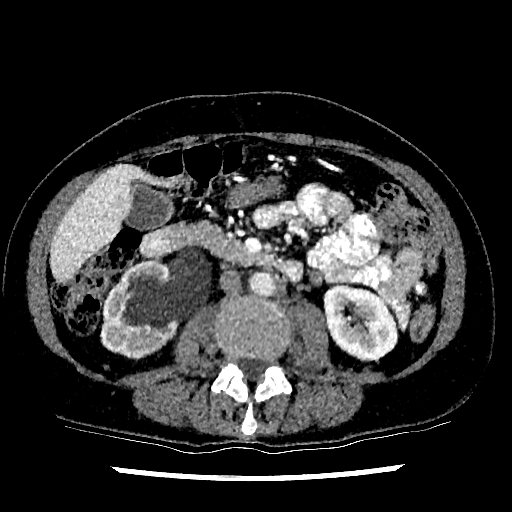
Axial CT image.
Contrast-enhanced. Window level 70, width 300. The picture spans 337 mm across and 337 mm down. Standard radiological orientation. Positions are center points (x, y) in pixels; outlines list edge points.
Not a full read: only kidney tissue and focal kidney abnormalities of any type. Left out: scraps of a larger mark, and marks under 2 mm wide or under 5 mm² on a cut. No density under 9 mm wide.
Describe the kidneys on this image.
Right kidney tissue: outline (149, 261) (153, 261) (154, 263) (163, 264) (169, 269) (169, 283) (146, 280) (139, 281) (137, 284) (133, 284) (126, 291) (126, 295) (129, 298) (128, 304) (126, 305) (125, 317) (128, 319) (129, 324) (133, 327) (145, 327) (146, 325) (150, 325) (151, 327) (160, 327) (161, 325) (166, 324) (170, 321) (176, 321) (178, 328) (176, 329) (175, 337) (163, 349) (156, 352) (155, 354) (151, 354) (150, 356) (144, 357) (143, 359) (134, 360) (122, 356) (121, 354) (114, 354) (103, 345) (103, 310) (105, 309) (106, 302) (108, 301) (109, 295) (111, 294) (111, 290) (122, 280) (126, 270) (130, 269) (132, 266) (136, 266) (137, 264) (148, 263). Left kidney tissue: outline (337, 286) (348, 286) (354, 287) (355, 289) (369, 290) (370, 292) (380, 296) (386, 301) (387, 307) (392, 313) (393, 318) (397, 322) (398, 342) (397, 346) (387, 356) (379, 360) (378, 362) (365, 362) (364, 360) (357, 359) (356, 357) (351, 356) (347, 352) (343, 351) (334, 342) (333, 337) (331, 336) (330, 329) (328, 328) (326, 312) (324, 307) (324, 297) (325, 293) (328, 290), at the level of its lower pole.
No focal abnormality is recorded in either kidney on this cut.